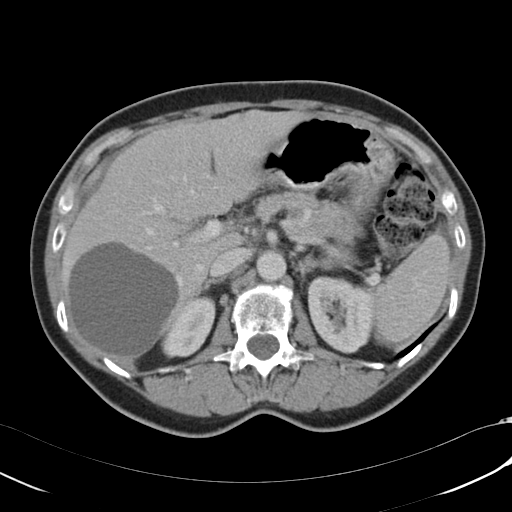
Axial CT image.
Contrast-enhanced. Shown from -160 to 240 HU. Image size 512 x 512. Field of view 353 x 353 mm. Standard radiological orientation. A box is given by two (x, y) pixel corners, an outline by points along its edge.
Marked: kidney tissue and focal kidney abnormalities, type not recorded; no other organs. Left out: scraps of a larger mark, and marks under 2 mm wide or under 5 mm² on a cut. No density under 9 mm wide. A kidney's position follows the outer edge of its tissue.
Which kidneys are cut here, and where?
The right renal parenchyma is at (162, 297)-(217, 358); the slice crosses its upper third. Left kidney tissue: (306, 276)-(375, 354), cut through its upper third.
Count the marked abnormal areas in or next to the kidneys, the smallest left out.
None.
No focal abnormality is marked in either kidney on this image.